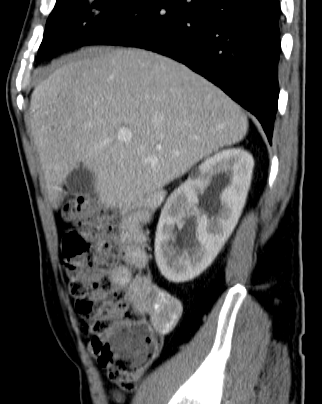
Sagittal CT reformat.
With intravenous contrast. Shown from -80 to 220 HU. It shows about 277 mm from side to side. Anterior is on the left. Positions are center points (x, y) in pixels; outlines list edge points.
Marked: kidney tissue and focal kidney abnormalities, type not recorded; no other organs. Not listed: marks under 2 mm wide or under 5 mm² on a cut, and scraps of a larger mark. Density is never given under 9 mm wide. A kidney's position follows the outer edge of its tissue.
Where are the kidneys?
Right kidney tissue: outline (235, 147) (240, 147) (248, 152) (254, 160) (250, 186) (246, 198) (246, 204) (242, 209) (241, 216) (237, 221) (225, 246) (214, 259) (211, 266) (194, 280) (191, 280) (189, 282) (169, 282) (160, 273) (155, 260) (156, 231) (157, 225) (160, 220) (162, 208) (170, 194) (178, 186) (189, 177) (194, 179) (200, 176) (200, 164) (202, 162) (218, 152) (227, 148).
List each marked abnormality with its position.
- The right kidney has a lesion of 12 by 9 mm, anterior part, at center (195, 172).